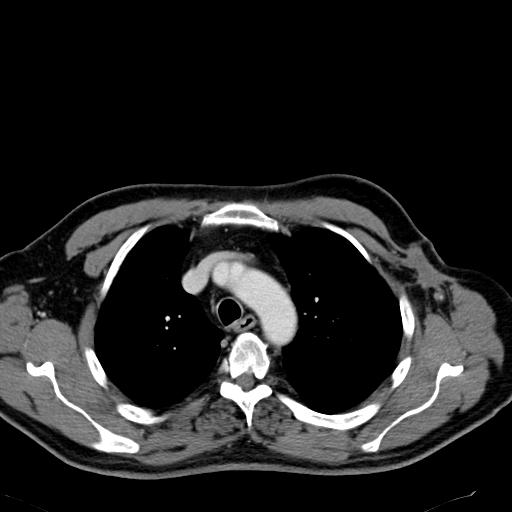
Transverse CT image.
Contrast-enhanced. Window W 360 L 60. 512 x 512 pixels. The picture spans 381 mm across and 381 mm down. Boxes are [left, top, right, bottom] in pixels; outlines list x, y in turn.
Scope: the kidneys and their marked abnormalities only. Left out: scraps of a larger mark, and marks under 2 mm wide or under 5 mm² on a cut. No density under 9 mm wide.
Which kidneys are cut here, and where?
The slice lies above the level of the kidneys, by roughly 20 cm; no kidney tissue is cut.
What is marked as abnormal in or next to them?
None.